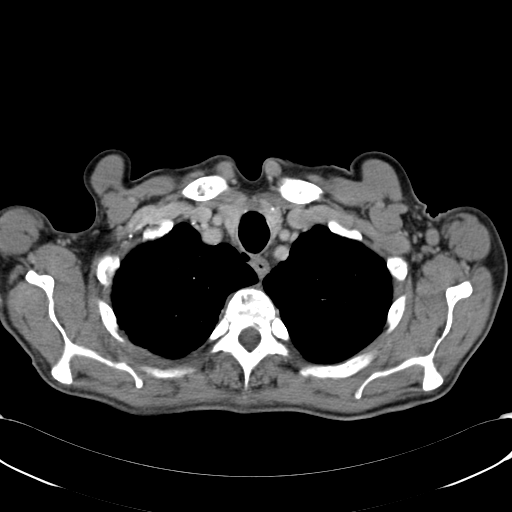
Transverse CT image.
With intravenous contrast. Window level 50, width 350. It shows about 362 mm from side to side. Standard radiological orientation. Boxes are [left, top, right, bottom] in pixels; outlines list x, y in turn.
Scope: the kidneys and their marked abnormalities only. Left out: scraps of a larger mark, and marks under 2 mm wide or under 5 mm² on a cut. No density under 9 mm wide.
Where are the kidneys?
The slice lies above the level of the kidneys, by about 26 cm; no kidney tissue is cut.
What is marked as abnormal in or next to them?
None.